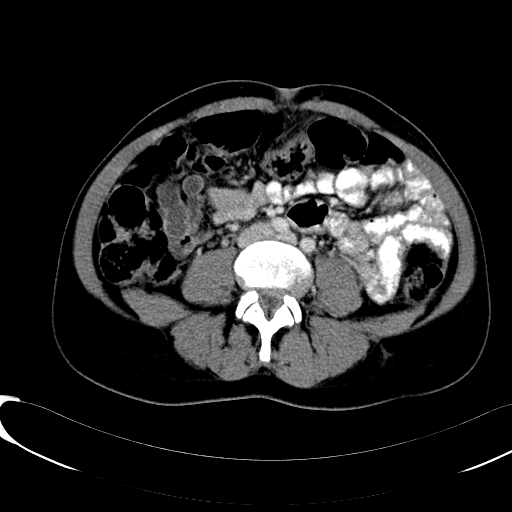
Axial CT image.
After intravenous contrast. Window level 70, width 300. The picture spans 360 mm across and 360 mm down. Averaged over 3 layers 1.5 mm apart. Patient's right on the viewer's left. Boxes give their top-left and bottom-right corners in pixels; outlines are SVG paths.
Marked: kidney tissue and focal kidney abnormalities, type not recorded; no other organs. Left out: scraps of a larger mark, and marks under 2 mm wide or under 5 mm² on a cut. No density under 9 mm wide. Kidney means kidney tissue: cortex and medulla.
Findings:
This slice is less than 3 cm below the level of the kidneys and shows no kidney.